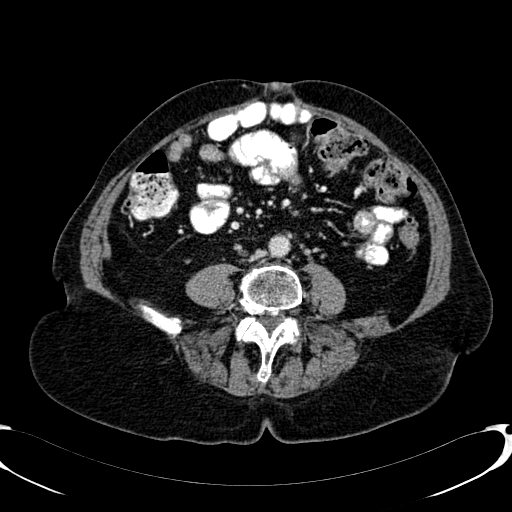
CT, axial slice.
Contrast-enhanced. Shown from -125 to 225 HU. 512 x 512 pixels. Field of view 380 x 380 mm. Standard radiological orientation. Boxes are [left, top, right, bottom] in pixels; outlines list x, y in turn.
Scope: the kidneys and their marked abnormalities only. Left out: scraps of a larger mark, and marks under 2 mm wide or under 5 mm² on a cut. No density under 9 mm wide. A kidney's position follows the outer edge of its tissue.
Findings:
The slice lies below the level of the kidneys, by less than 3 cm; no kidney tissue is cut.